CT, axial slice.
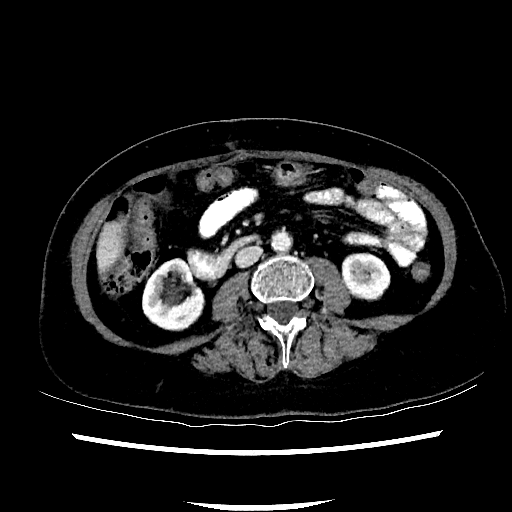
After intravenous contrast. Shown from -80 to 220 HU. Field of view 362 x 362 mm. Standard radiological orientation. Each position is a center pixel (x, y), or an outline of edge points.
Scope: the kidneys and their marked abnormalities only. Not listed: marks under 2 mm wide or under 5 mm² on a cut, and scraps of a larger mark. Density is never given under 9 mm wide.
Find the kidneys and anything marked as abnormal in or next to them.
Right kidney tissue: outline (173, 258) (180, 258) (186, 263) (186, 266) (191, 274) (192, 283) (180, 278) (178, 275) (173, 273) (168, 273) (162, 284) (163, 291) (160, 296) (161, 301) (165, 305) (176, 308) (195, 294) (197, 290) (202, 291) (204, 298) (202, 310) (195, 322) (184, 329) (166, 329) (165, 327) (157, 326) (155, 322) (152, 322) (146, 316) (142, 308) (143, 290) (149, 282) (150, 278) (164, 263) (169, 260) (172, 260); the slice crosses its lower pole. Left kidney tissue: outline (360, 254) (373, 256) (384, 264) (388, 272) (390, 278) (389, 285) (383, 295) (376, 299) (363, 299) (356, 296) (349, 291) (344, 282) (344, 279) (342, 278) (342, 266) (344, 264) (344, 261) (351, 256), cut through its lower pole.
No lesion is recorded in either kidney on this cut.